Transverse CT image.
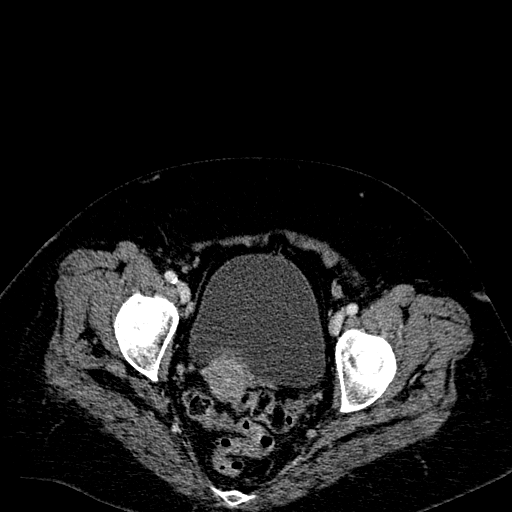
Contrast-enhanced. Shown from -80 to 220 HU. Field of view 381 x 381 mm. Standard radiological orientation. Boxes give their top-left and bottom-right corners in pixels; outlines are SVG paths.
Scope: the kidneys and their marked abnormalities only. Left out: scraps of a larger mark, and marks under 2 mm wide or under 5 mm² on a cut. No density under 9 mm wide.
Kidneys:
The slice lies below the level of the kidneys, by roughly 13 cm; no kidney tissue is cut.